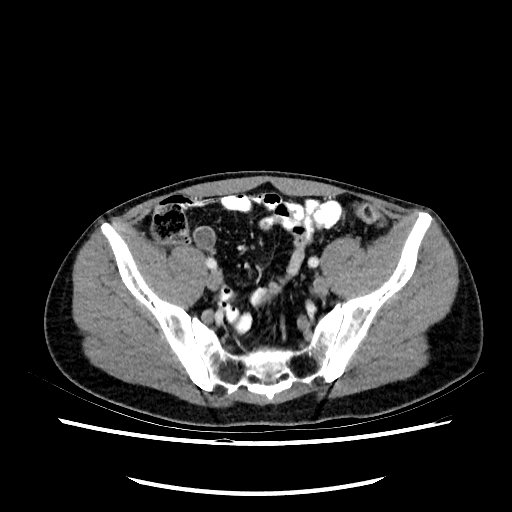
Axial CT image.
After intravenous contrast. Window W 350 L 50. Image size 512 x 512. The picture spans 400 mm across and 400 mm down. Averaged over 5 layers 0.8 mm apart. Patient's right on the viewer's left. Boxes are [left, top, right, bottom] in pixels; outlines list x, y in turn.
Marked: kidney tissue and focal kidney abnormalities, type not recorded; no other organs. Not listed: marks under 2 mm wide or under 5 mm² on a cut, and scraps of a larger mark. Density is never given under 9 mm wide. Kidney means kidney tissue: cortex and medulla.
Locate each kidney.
This slice is about 11 cm below the level of the kidneys and shows no kidney.
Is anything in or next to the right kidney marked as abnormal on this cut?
No.
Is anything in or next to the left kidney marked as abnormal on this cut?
No.